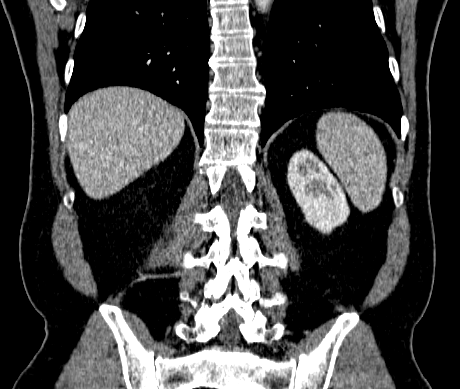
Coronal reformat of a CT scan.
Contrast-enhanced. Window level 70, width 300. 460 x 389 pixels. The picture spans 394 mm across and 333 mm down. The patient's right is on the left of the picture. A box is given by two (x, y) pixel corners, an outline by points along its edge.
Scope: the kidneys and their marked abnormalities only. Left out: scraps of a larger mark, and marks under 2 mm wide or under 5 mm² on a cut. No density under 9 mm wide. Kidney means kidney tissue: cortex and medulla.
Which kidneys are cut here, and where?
The right kidney is not seen on this cut. Left kidney tissue: outline (299, 149) (310, 149) (323, 163) (325, 163) (334, 178) (338, 182) (345, 196) (348, 210) (346, 217) (331, 230) (321, 230) (319, 228) (315, 228) (306, 213) (297, 202) (292, 187) (289, 184) (288, 168) (290, 158).
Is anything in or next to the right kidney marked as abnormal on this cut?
No.
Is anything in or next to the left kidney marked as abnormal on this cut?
No. The left kidney shows no marked focal abnormality here.